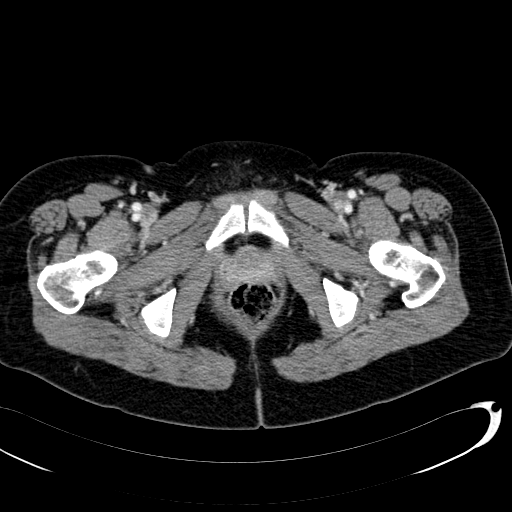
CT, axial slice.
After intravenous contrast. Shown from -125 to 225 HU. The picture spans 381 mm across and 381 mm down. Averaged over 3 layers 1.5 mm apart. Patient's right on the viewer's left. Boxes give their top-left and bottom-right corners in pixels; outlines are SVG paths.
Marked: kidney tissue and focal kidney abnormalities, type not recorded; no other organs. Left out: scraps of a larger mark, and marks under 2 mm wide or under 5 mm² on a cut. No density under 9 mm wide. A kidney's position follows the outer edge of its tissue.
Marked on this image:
The slice lies below the level of the kidneys, by roughly 18 cm; no kidney tissue is cut.